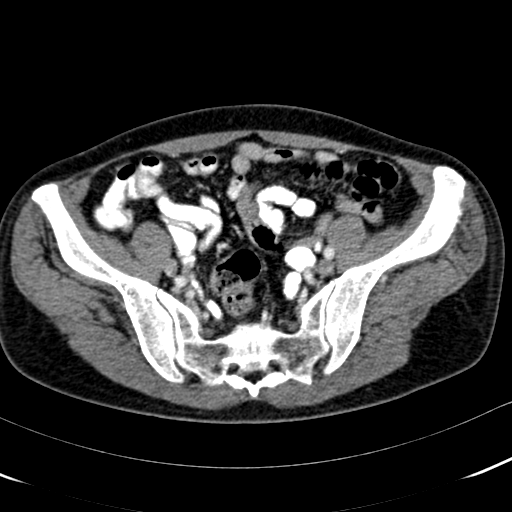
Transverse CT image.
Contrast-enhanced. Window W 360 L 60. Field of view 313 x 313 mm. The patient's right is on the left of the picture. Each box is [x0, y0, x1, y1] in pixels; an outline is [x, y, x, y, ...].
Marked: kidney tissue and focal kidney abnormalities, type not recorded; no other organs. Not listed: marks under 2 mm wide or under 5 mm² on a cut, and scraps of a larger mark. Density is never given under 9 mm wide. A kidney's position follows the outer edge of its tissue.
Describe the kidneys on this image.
This slice is roughly 10 cm below the level of the kidneys and shows no kidney.